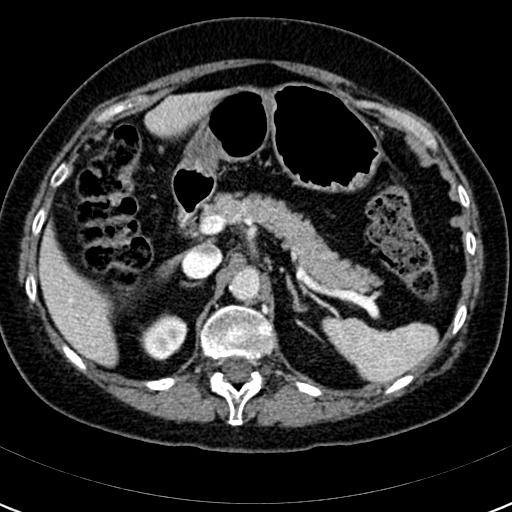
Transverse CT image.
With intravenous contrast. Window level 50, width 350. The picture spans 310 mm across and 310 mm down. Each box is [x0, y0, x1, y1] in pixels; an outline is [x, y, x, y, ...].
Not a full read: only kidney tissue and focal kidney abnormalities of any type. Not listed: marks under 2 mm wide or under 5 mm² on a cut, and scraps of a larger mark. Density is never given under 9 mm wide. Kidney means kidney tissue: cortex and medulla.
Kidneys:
The right renal parenchyma is at [140, 315, 189, 360], cut through its upper pole. The left kidney ends at about this level.
No focal abnormality is marked in the right kidney on this image.